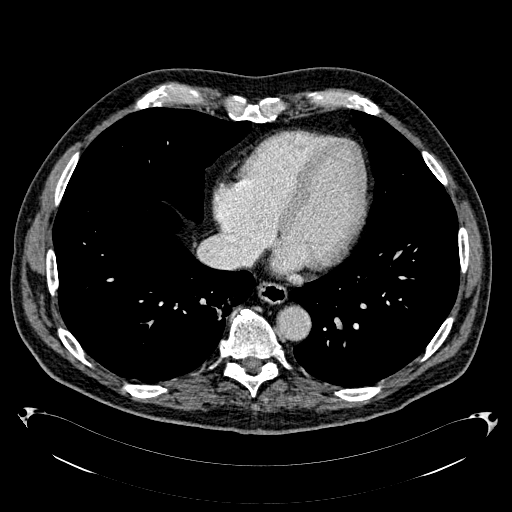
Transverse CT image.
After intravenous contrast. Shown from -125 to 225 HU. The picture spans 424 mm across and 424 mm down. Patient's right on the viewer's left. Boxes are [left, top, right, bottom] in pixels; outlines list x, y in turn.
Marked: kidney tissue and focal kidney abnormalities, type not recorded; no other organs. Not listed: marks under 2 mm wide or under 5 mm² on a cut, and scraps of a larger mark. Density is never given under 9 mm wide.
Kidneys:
No kidney is on this slice, which lies about 8 cm above the level of the kidney.